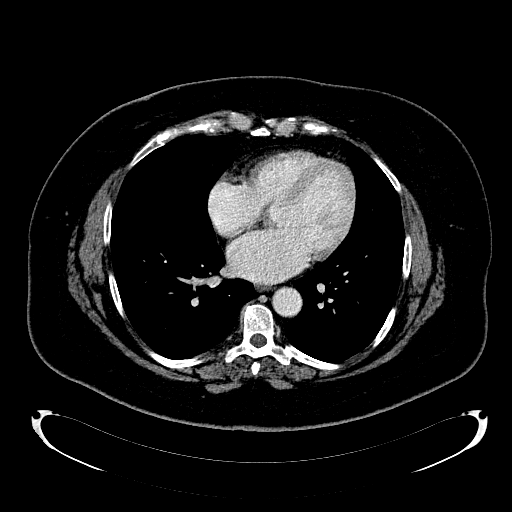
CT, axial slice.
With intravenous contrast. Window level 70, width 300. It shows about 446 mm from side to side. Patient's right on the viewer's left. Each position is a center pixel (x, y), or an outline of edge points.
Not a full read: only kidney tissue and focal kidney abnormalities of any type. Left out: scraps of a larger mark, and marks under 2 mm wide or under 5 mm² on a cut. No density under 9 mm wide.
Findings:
The slice lies above the level of the kidneys, by roughly 11 cm; no kidney tissue is cut.